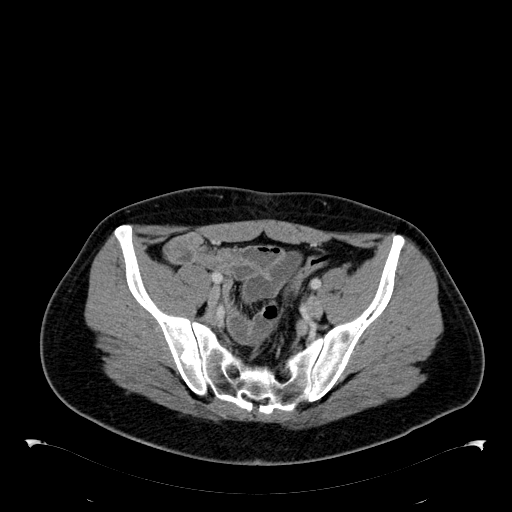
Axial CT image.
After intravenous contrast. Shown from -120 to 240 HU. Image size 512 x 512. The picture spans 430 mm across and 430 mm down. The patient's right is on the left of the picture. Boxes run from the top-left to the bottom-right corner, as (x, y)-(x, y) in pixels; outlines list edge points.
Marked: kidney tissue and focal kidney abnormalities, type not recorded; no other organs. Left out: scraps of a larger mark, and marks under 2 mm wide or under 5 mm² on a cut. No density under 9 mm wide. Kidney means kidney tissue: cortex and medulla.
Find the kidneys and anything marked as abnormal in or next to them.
No kidney is on this slice, which lies roughly 13 cm below the level of the kidneys.